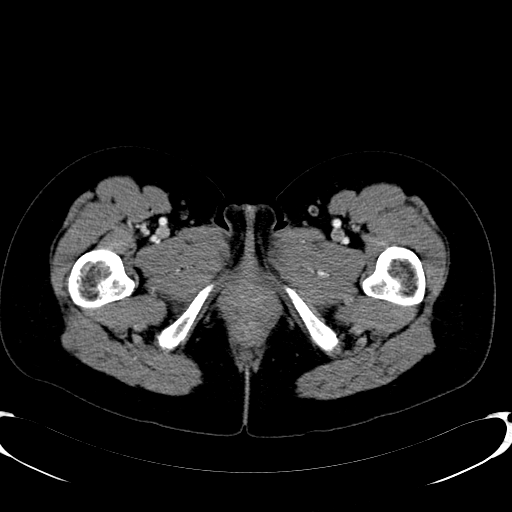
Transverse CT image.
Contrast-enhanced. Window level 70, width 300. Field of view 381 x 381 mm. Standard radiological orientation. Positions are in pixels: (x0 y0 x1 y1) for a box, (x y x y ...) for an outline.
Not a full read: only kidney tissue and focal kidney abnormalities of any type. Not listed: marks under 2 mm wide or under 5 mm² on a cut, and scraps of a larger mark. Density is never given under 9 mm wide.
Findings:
The slice lies below the level of the kidneys, by roughly 24 cm; no kidney tissue is cut.